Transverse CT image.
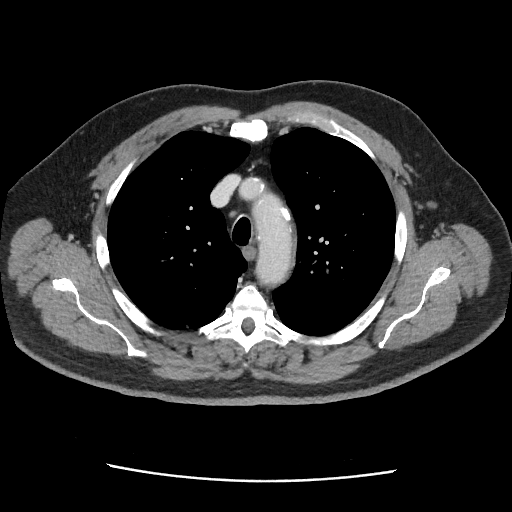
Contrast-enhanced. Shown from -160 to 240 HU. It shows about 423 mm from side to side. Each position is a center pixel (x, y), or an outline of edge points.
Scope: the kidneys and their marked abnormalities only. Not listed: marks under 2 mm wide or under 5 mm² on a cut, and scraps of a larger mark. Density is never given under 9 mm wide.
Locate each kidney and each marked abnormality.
This slice is roughly 20 cm above the level of the kidneys and shows no kidney.